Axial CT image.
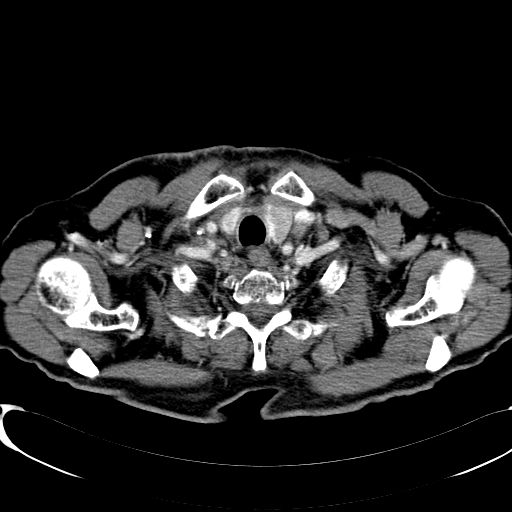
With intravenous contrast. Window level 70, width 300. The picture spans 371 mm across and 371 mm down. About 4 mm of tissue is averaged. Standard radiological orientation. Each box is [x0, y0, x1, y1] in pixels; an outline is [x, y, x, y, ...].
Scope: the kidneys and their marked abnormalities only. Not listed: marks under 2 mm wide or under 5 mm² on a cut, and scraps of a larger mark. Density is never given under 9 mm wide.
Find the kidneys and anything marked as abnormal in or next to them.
This slice is roughly 24 cm above the level of the kidneys and shows no kidney.